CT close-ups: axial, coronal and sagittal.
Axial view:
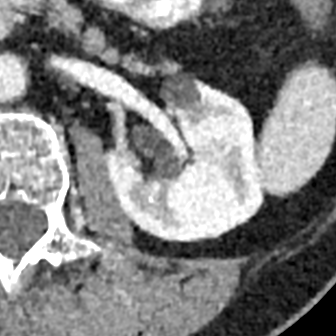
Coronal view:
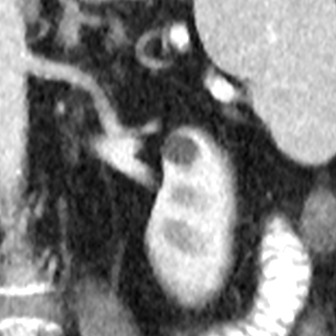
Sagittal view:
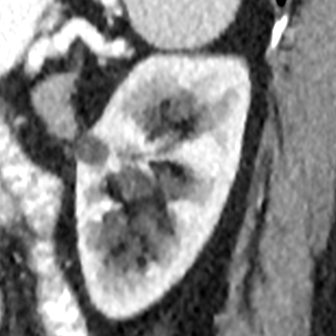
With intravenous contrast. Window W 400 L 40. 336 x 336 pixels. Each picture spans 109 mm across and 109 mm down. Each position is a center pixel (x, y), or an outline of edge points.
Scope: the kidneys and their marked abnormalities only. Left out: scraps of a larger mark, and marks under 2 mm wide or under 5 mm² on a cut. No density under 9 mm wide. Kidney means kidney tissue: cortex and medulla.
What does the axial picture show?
Left kidney tissue: outline (196, 84) (205, 86) (210, 92) (215, 92) (227, 97) (231, 102) (235, 103) (246, 112) (252, 137) (252, 151) (255, 158) (256, 171) (264, 195) (263, 200) (260, 204) (259, 211) (256, 206) (252, 214) (246, 216) (231, 229) (222, 229) (210, 238) (188, 241) (156, 238) (153, 237) (155, 234) (153, 231) (145, 228) (143, 225) (137, 224) (127, 213) (114, 191) (109, 176) (108, 162) (115, 153) (126, 153) (132, 157) (134, 167) (147, 177) (156, 189) (162, 189) (171, 194) (174, 189) (186, 185) (196, 175) (196, 170) (204, 156) (192, 143) (185, 128) (185, 120) (173, 111) (173, 106) (189, 107) (192, 105) (199, 97) (195, 90), cut through its mid portion.
The left kidney has an abnormality of 1.2 x 1.1 cm, anterior part, at center (180, 90); average density 10 HU, near water density, darker than the nearby kidney tissue (about 160 HU).
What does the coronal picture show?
Left kidney tissue: outline (184, 130) (190, 130) (209, 141) (209, 146) (220, 157) (224, 164) (224, 179) (231, 185) (234, 191) (227, 266) (214, 284) (200, 298) (191, 298) (185, 295) (173, 286) (162, 272) (152, 265) (148, 243) (151, 231) (151, 218) (162, 197) (165, 158) (170, 158) (175, 163) (187, 164) (193, 158) (196, 151) (192, 142) (183, 136) (182, 132).
Abnormality of the left kidney, 1.1 x 1.0 cm, at center (178, 149).
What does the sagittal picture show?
Left kidney tissue: outline (156, 57) (240, 59) (244, 61) (251, 77) (251, 104) (242, 127) (242, 150) (236, 169) (235, 180) (223, 198) (207, 242) (185, 272) (160, 298) (127, 317) (118, 318) (109, 315) (98, 307) (92, 295) (80, 257) (77, 244) (77, 161) (81, 160) (88, 164) (97, 164) (104, 159) (107, 154) (107, 150) (92, 135) (92, 131) (105, 115) (107, 108) (131, 74) (142, 63).
1.1 x 1.0 cm abnormality of the left kidney, anterior mid portion, at center (90, 148).
Axial center (180, 90), coronal center (178, 149) and sagittal center (90, 148) show the same abnormality: left kidney, anterior mid portion, 12 mm wide, 11 mm deep and 10 mm tall on these cuts.